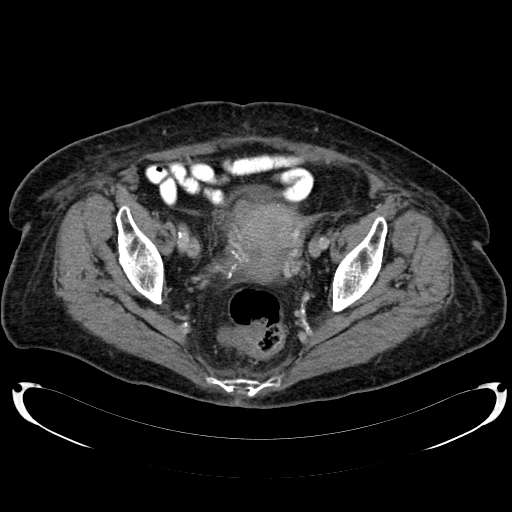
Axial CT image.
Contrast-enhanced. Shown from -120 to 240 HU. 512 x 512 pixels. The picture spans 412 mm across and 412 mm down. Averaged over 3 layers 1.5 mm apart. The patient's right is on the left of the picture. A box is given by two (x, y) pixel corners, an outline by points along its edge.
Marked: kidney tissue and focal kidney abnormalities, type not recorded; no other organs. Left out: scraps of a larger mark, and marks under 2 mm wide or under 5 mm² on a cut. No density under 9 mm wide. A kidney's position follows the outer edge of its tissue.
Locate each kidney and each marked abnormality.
This slice is roughly 12 cm below the level of the kidneys and shows no kidney.